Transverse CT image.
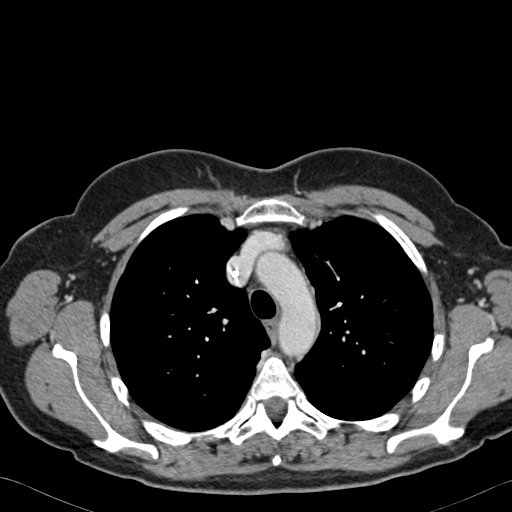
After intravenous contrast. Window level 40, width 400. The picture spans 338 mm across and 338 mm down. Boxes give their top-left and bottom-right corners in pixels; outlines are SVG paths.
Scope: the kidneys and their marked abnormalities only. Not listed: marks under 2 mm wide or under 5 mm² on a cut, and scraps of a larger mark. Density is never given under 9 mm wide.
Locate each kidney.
No kidney is on this slice, which lies about 17 cm above the level of the kidneys.
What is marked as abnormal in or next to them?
None.